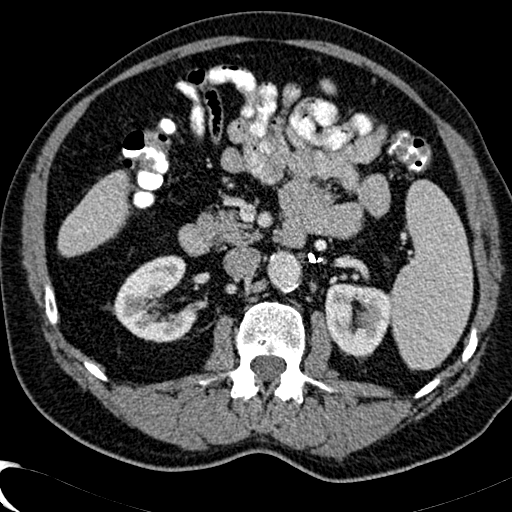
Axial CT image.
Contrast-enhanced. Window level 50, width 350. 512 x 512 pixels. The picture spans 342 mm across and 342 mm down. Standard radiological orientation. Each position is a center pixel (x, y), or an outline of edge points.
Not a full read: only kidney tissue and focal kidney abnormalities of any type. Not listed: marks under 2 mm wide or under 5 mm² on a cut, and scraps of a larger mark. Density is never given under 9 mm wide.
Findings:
Right kidney tissue: outline (166, 256) (180, 257) (183, 260) (183, 262) (185, 262) (185, 273) (183, 277) (180, 279) (180, 281) (171, 290) (169, 290) (165, 295) (157, 299) (160, 305) (158, 305) (157, 307) (152, 307) (148, 310) (151, 313) (157, 313) (160, 319) (168, 319) (172, 314) (177, 314) (183, 310) (195, 310) (196, 319) (193, 323) (192, 328) (183, 337) (176, 338) (175, 340) (172, 340) (170, 342) (156, 342) (152, 340) (147, 340) (146, 338) (138, 337) (137, 335) (133, 334) (118, 319) (117, 315) (115, 314) (114, 308) (115, 299) (117, 298) (118, 292) (120, 291) (123, 284) (126, 282) (127, 278) (133, 272) (137, 271) (141, 266) (146, 265) (148, 262) (152, 262) (153, 260) (158, 259) (159, 257), cut through its interpolar region. Left kidney tissue: outline (335, 285) (352, 285) (357, 288) (377, 288) (386, 294) (391, 303) (391, 316) (387, 324) (386, 330) (379, 344) (369, 355) (358, 356) (347, 353) (337, 345) (331, 335) (327, 324) (325, 303) (328, 290).
No lesion is recorded in either kidney on this cut.